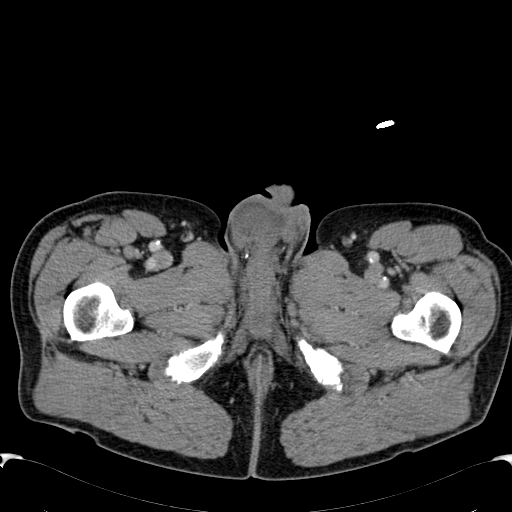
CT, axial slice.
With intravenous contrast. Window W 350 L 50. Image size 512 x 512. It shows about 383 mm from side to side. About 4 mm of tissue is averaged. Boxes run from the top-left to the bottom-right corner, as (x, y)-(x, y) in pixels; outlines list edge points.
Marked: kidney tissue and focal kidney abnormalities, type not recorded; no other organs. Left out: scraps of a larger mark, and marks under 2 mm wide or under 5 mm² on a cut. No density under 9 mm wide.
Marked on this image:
This slice is about 24 cm below the level of the kidneys and shows no kidney.